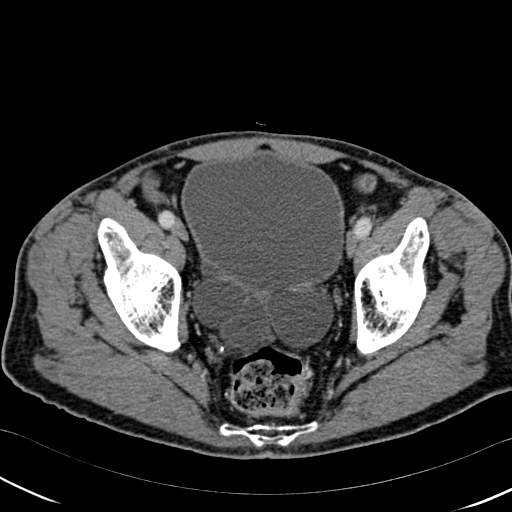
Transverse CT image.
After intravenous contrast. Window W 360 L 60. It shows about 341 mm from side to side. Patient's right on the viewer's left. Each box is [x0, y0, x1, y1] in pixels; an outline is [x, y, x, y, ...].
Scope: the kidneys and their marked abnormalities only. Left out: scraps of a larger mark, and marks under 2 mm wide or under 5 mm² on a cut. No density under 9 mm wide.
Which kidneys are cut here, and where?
No kidney is on this slice, which lies roughly 15 cm below the level of the kidneys.
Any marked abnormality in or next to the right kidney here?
No.
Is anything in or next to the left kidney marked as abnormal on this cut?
No.